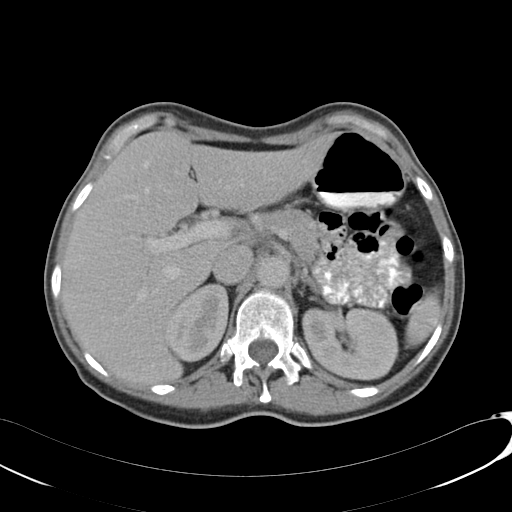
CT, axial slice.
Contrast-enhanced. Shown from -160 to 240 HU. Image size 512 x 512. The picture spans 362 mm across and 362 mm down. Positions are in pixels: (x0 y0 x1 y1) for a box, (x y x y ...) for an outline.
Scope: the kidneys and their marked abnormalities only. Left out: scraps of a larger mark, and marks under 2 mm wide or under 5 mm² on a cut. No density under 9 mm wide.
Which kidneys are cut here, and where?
Right kidney tissue: (165 283 231 364), at the level of its upper pole. Left kidney (300 307 400 382), at the level of its interpolar region.
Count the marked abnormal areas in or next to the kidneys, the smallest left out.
None.
No abnormality is recorded in either kidney on this cut.